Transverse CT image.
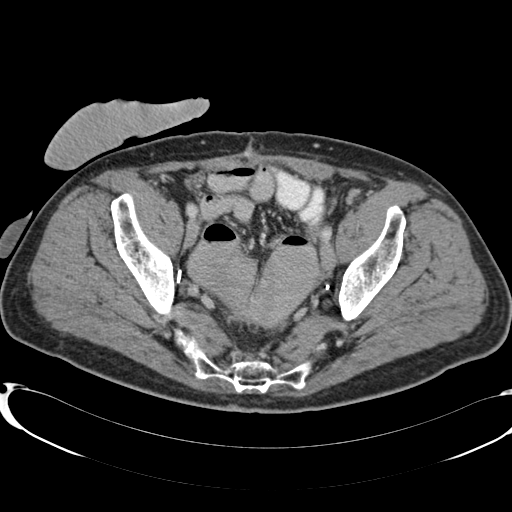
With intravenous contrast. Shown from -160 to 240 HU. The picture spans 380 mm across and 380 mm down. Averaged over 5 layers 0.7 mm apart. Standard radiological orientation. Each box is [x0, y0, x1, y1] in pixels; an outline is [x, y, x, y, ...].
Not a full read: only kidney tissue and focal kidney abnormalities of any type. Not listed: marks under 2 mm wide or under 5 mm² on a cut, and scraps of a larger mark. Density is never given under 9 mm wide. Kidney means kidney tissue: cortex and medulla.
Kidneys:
This slice is roughly 10 cm below the level of the kidney and shows no kidney.